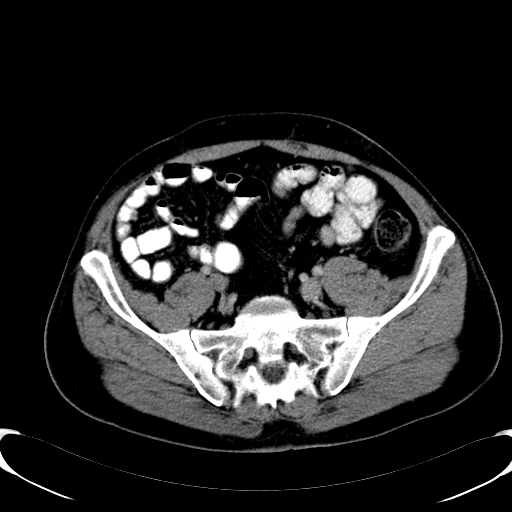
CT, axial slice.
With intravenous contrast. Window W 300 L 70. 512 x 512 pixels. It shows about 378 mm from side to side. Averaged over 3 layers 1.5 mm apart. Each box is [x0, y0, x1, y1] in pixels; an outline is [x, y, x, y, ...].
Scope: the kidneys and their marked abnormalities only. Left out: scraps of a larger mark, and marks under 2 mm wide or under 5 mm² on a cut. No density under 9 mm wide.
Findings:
This slice is about 6 cm below the level of the kidney and shows no kidney.